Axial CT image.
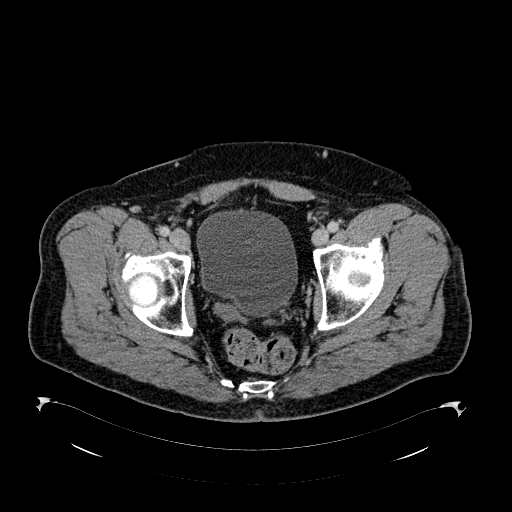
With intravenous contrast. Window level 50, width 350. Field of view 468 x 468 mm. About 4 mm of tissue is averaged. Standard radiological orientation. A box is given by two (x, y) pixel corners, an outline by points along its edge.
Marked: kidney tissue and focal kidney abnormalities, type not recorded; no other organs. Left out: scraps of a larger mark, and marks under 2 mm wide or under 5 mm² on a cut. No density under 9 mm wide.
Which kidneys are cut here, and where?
This slice is roughly 19 cm below the level of the kidneys and shows no kidney.
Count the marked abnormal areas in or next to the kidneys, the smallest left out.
None.